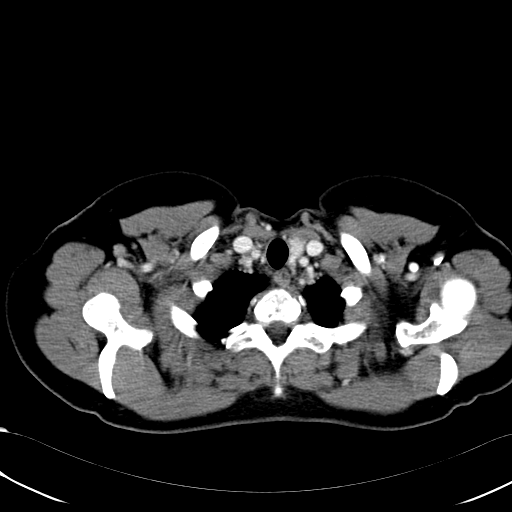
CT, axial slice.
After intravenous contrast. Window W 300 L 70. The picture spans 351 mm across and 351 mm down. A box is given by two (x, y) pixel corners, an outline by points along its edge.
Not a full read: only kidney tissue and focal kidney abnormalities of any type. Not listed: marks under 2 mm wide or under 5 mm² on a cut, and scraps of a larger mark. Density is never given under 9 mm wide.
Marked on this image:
This slice is roughly 22 cm above the level of the kidneys and shows no kidney.